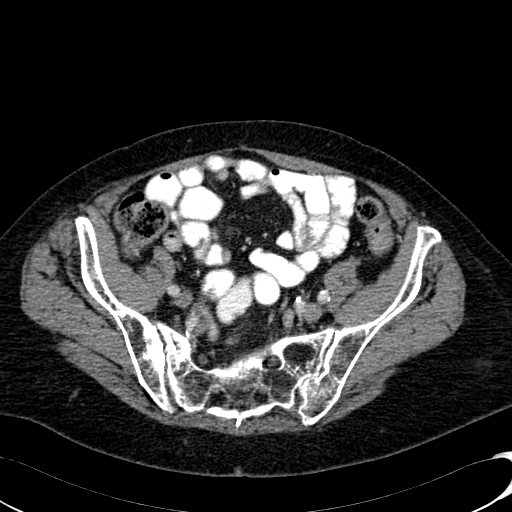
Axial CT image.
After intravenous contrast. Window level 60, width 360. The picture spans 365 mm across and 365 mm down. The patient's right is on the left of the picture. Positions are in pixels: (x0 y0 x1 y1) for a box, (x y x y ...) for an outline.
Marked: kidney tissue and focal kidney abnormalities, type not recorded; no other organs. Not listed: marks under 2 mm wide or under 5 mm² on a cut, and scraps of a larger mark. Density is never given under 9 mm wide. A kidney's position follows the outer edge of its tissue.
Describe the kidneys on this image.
This slice is roughly 6 cm below the level of the kidneys and shows no kidney.